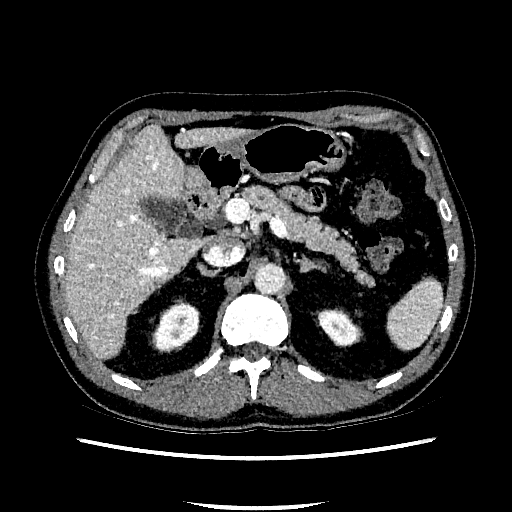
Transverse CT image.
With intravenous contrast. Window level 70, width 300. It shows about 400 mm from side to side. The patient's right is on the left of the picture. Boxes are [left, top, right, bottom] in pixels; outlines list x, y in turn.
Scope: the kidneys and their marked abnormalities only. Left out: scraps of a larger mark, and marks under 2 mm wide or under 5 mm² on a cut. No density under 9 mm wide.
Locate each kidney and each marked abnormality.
The right renal parenchyma is at [150, 301, 202, 353], at the level of its upper pole. Left kidney tissue: [315, 308, 366, 348], cut through its upper pole.
No lesion is recorded in either kidney on this cut.